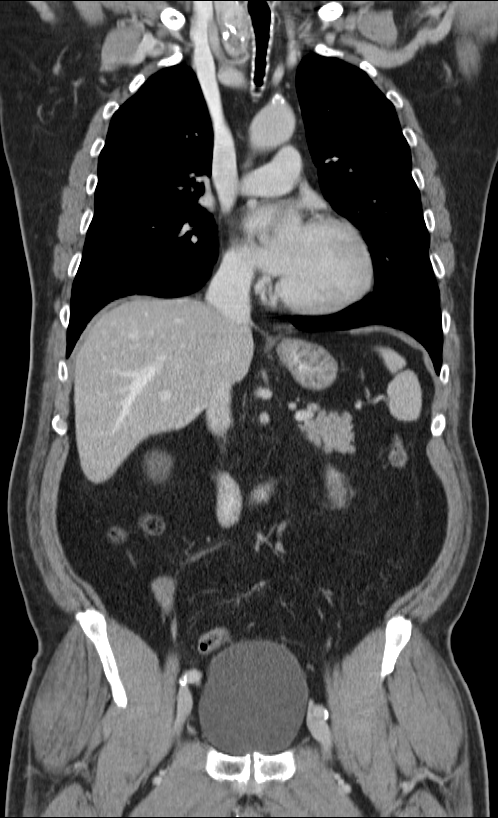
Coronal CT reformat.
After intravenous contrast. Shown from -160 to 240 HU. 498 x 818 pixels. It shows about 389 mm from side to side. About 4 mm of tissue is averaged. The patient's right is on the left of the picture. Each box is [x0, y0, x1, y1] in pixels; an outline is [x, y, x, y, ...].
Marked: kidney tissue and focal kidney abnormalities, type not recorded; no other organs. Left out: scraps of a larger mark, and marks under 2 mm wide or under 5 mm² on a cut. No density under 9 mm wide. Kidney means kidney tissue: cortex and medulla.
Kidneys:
On the right, this cut meets only the abnormality; it joins the kidney tissue on other slices. Left kidney tissue: [325, 469, 346, 507].
The right kidney has an abnormality of 2.5 x 2.5 cm, at [142, 450, 176, 484]; about 5 HU inside.